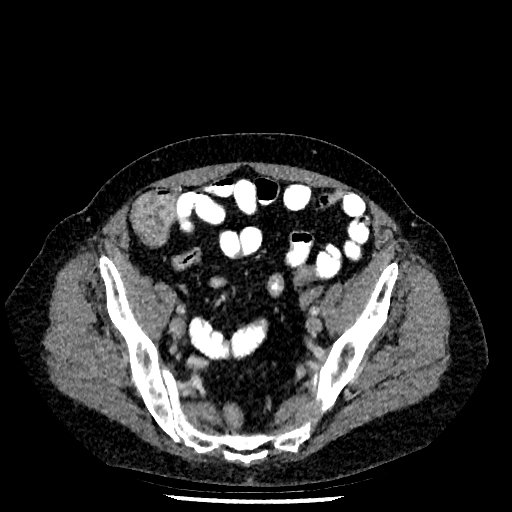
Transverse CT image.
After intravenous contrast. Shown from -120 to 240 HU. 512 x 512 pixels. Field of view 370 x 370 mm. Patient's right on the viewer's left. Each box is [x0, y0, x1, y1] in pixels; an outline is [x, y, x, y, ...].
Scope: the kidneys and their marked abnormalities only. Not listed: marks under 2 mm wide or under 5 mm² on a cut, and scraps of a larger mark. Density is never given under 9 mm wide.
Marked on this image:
This slice is about 8 cm below the level of the kidneys and shows no kidney.